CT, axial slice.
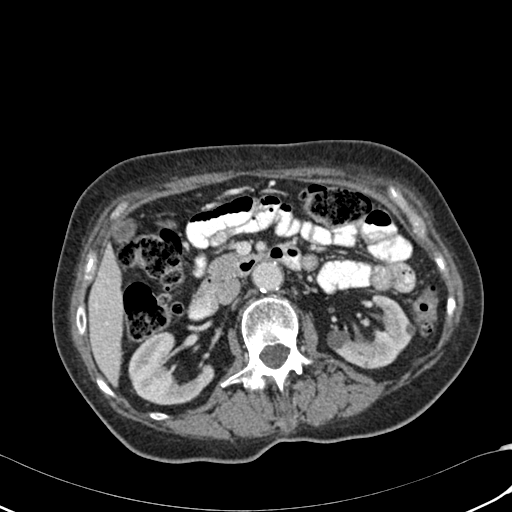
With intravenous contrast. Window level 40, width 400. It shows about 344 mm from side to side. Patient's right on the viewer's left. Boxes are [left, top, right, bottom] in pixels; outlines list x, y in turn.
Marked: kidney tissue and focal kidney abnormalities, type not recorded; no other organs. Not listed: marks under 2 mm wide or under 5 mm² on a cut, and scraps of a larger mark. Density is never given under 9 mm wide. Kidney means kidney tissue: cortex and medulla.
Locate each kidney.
Right kidney tissue: [127, 330, 216, 407]; the slice crosses its middle third. Left kidney tissue: outline [377, 295, 385, 296, 386, 298, 391, 299, 402, 308, 403, 312, 408, 317, 409, 322, 406, 331, 412, 337, 408, 345, 397, 355, 396, 359, 390, 365, 382, 366, 381, 368, 368, 368, 367, 362, 365, 363, 364, 367, 354, 365, 353, 363, 345, 360, 336, 350, 340, 349, 345, 344, 351, 341, 370, 342, 375, 337, 375, 333, 378, 330, 384, 329, 383, 312, 379, 308, 375, 307, 374, 303, 372, 302, 372, 298], at the level of its middle third.
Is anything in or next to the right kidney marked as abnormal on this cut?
None to list on this cut.
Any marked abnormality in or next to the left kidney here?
Yes. The left kidney has a lesion of 16 x 14 mm, medial part, at [326, 330, 352, 351]; average density 10 HU, close to water in density, darker than the nearby kidney tissue (about 105 HU). Left renal lesion, at [364, 361, 369, 369]; smaller than 5 mm in this plane. 10 x 7 mm lesion of the left kidney, lateral part, at [405, 322, 418, 339].